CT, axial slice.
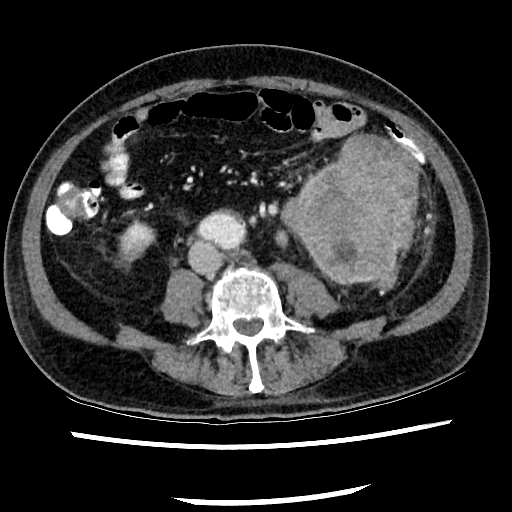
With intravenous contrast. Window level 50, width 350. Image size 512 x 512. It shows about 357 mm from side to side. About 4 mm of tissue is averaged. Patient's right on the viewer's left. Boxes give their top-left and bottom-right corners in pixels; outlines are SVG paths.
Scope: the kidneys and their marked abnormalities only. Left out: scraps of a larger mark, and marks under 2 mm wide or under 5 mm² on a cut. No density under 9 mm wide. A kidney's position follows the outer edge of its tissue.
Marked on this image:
Right kidney tissue: outline M135 222H143L144 224L149 225L155 231V241L149 247H147L145 251L138 258H136L133 261H125L123 260L122 255L120 254V241L122 240L123 234L125 233L126 229L130 227L132 224H134Z, at the level of its lower pole. No left kidney tissue is outlined on this cut, only the abnormality.
The left kidney has an abnormality of 110 mm, outline M356 134L380 136L396 143L399 147L408 153L416 169L417 208L413 219V237L409 248L406 251H401L396 254L397 278L391 288H381L378 282H375L373 280L354 284H342L336 282L311 256L306 246L296 233L290 227L286 226L283 223L281 217L285 202L290 198L298 197L305 188L307 181L312 176L320 170L339 160L345 141L349 137Z; attenuation near 70 HU.
The right kidney shows no marked abnormality here.